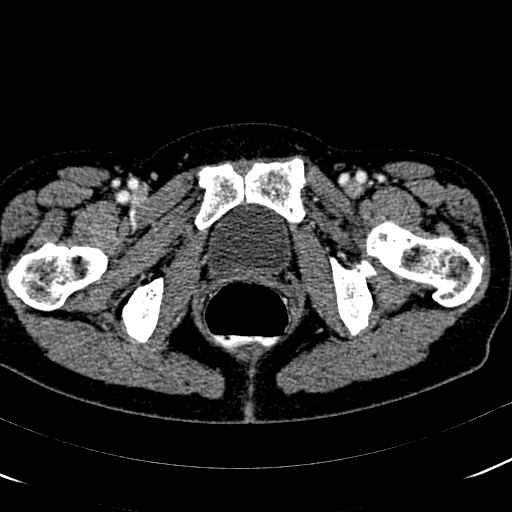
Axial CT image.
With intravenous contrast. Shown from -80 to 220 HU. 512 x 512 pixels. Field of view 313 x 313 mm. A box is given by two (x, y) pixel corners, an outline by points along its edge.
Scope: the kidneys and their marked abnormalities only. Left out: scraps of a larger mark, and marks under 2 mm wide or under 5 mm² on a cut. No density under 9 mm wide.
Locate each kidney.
The slice lies below the level of the kidneys, by about 19 cm; no kidney tissue is cut.
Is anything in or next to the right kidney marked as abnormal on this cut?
No.
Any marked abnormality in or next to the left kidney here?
No.